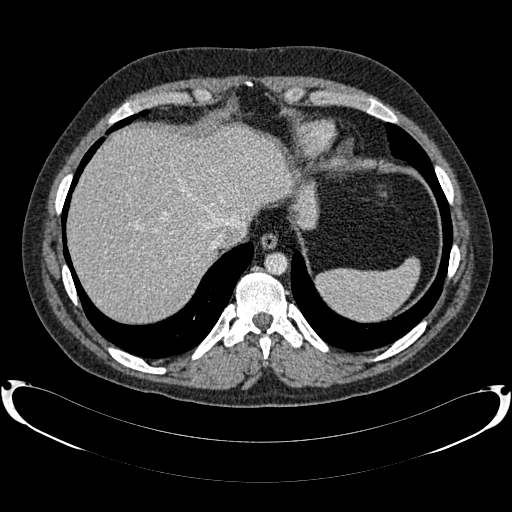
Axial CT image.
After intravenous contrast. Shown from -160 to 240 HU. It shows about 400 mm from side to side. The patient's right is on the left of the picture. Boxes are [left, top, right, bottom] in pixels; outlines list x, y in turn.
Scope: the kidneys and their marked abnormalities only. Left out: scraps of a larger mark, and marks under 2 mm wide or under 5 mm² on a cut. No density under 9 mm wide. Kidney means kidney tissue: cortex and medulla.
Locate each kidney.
This slice is about 7 cm above the level of the kidneys and shows no kidney.
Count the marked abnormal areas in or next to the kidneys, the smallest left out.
None.